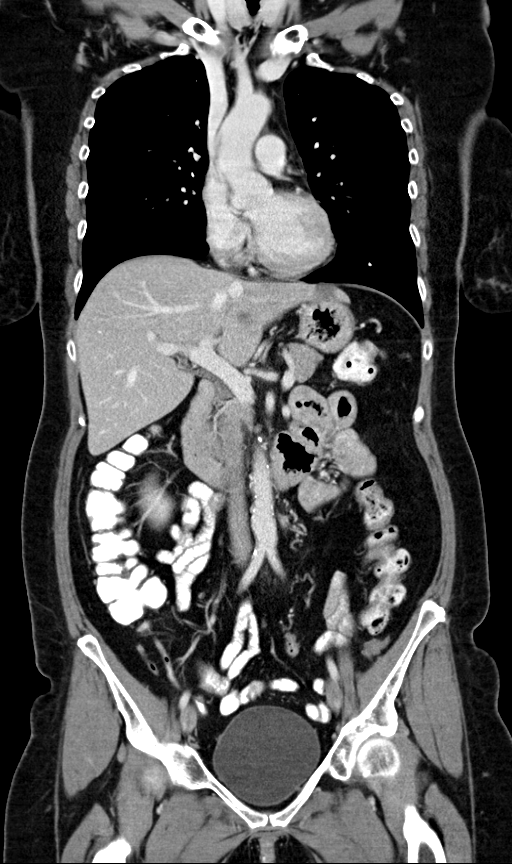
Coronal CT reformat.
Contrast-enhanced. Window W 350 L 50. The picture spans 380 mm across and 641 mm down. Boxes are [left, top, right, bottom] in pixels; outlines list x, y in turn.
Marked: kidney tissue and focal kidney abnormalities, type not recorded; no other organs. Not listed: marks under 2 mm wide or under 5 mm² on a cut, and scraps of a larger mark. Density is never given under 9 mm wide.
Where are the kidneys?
Right kidney tissue: [138, 481, 177, 530]. No left kidney on this image.
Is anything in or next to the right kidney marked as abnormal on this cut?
No. The right kidney shows no marked lesion here.
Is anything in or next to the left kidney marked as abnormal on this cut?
No.